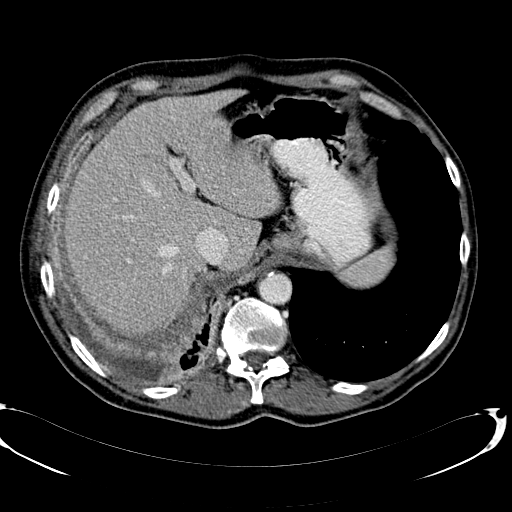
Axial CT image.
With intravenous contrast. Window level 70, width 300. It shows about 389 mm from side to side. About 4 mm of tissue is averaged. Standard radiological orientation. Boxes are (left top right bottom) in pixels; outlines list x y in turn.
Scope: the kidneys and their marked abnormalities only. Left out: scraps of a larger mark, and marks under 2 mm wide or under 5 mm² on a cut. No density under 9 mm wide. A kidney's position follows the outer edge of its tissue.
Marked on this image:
No kidney is on this slice, which lies less than 3 cm above the level of the kidney.